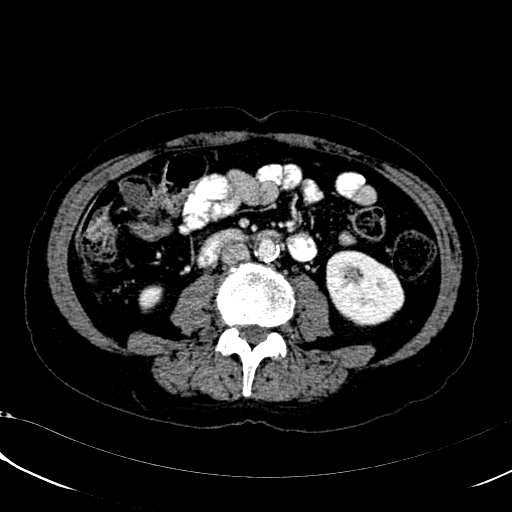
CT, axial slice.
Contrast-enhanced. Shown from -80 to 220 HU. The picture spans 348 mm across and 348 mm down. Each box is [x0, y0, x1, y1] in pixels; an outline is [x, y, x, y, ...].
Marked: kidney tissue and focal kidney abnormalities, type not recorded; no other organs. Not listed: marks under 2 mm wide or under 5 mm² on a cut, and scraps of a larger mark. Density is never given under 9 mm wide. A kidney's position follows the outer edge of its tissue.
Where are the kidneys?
Right kidney [139, 285, 162, 312], at the level of its lower pole. The left renal parenchyma is at [325, 249, 405, 327], at the level of its lower pole.
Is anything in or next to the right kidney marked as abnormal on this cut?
No. No lesion is recorded in the right kidney on this cut.
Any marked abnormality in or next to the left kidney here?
No. No lesion is recorded in the left kidney on this cut.